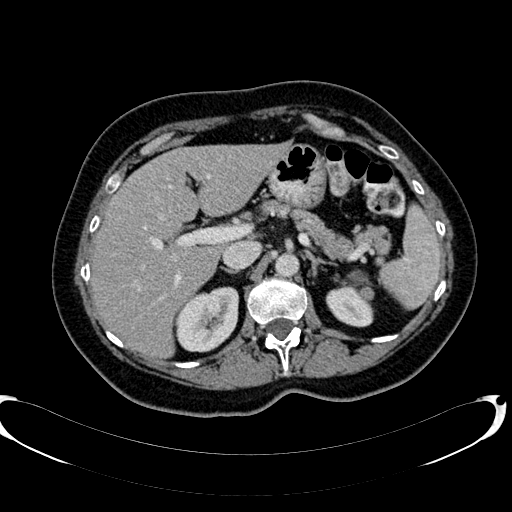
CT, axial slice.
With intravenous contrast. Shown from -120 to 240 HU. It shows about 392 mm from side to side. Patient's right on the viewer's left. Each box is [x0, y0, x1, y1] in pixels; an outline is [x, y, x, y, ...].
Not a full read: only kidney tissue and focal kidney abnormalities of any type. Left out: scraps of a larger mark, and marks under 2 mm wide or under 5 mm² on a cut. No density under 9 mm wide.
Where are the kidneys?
Right kidney tissue: outline [223, 287, 234, 288, 238, 294, 238, 320, 234, 330, 222, 344, 220, 344, 212, 350, 206, 352, 191, 352, 184, 349, 184, 347, 180, 344, 179, 341, 178, 319, 180, 312, 182, 311, 185, 304, 190, 302, 197, 295, 209, 294, 214, 289, 220, 289], cut through its upper pole. Left kidney tissue: outline [367, 287, 371, 291, 371, 302, 370, 301, 368, 303, 368, 305, 371, 307, 372, 311, 371, 323, 364, 327, 355, 327, 353, 325, 348, 325, 343, 321, 337, 319, 337, 317, 334, 315, 328, 306, 327, 296, 330, 291, 340, 289, 353, 289, 363, 297, 364, 289]; the slice crosses its upper pole.
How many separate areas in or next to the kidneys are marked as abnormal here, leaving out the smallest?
None.
No focal abnormality is marked in either kidney on this image.